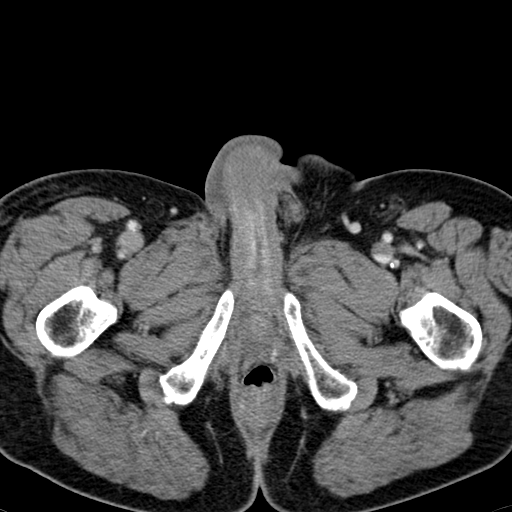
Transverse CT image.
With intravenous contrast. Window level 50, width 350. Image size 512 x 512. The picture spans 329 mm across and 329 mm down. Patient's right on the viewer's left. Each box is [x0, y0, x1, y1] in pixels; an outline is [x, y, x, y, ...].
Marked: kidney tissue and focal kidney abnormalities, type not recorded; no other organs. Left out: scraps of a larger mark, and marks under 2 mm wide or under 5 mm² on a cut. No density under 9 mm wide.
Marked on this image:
This slice is about 21 cm below the level of the kidneys and shows no kidney.